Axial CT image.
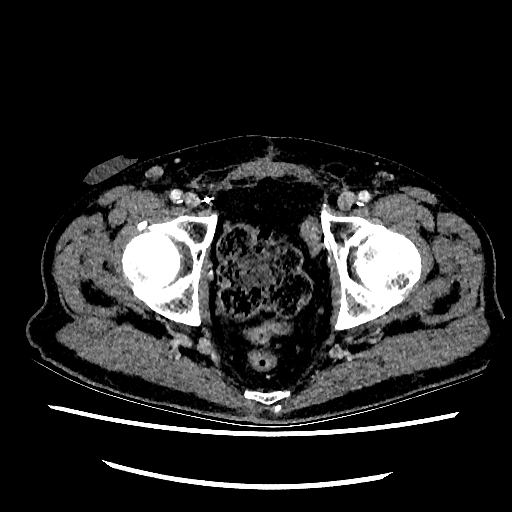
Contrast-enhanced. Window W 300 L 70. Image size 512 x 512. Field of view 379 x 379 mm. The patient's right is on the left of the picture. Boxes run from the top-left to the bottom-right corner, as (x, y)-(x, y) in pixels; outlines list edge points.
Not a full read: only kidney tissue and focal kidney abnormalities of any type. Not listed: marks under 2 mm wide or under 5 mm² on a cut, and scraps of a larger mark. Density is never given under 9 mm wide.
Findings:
No kidney is on this slice, which lies about 17 cm below the level of the kidneys.